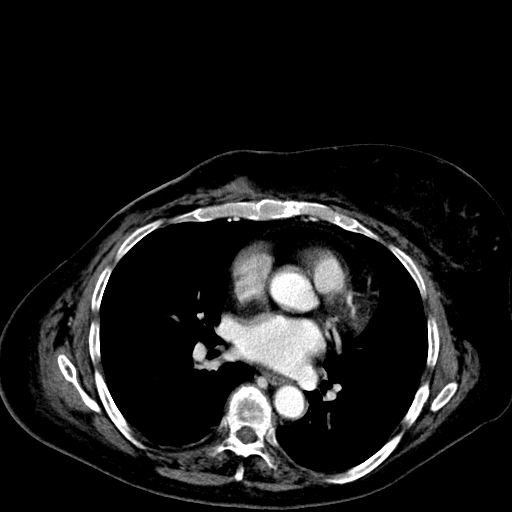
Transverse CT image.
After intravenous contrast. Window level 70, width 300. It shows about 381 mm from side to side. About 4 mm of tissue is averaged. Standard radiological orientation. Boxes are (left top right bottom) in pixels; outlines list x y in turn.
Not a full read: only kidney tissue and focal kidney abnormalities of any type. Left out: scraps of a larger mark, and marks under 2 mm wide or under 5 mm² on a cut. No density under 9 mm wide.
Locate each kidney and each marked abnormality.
The slice lies above the level of the kidneys, by roughly 9 cm; no kidney tissue is cut.